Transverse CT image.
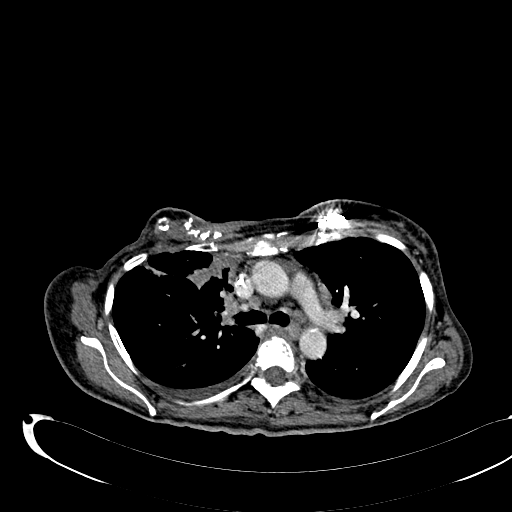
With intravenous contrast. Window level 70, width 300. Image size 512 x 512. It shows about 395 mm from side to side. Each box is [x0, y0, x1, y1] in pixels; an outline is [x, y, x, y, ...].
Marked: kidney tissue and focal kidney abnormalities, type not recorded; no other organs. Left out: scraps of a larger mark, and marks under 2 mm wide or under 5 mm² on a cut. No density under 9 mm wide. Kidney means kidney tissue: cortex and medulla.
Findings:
No kidney is on this slice, which lies about 14 cm above the level of the kidneys.